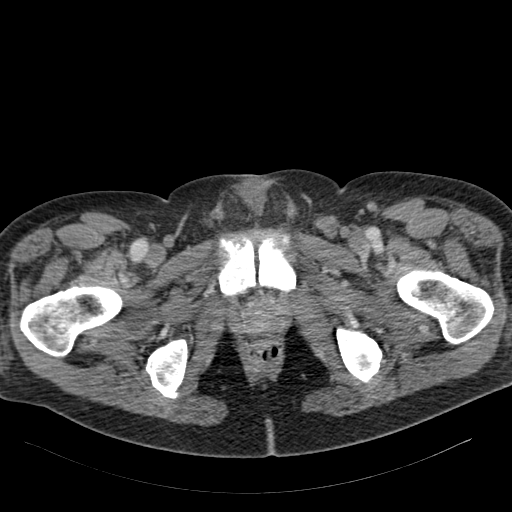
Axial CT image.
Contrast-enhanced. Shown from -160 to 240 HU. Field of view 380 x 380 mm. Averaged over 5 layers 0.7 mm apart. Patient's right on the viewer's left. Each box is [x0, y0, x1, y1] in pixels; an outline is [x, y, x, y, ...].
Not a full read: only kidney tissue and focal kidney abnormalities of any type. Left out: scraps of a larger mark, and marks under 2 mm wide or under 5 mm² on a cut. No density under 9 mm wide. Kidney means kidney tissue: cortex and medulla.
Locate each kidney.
No kidney is on this slice, which lies about 20 cm below the level of the kidneys.
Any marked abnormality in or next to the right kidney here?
No.
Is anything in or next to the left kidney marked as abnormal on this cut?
No.